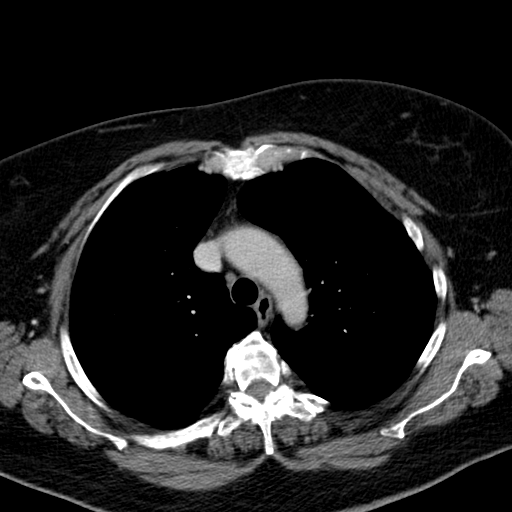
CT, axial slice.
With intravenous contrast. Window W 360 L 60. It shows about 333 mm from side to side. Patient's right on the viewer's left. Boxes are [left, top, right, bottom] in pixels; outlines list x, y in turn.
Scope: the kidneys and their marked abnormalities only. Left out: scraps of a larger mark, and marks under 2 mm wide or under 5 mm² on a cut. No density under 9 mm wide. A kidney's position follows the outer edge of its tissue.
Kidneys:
The slice lies above the level of the kidneys, by about 19 cm; no kidney tissue is cut.